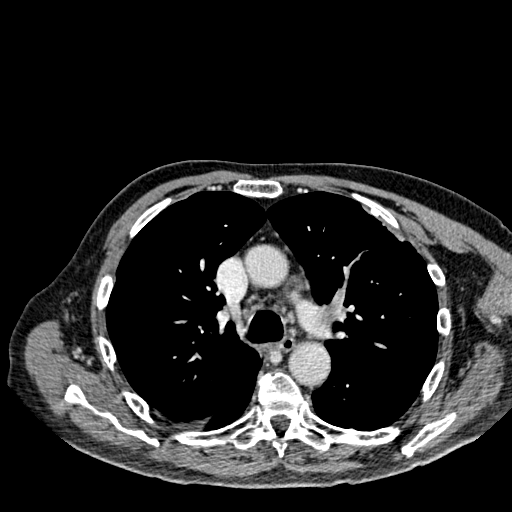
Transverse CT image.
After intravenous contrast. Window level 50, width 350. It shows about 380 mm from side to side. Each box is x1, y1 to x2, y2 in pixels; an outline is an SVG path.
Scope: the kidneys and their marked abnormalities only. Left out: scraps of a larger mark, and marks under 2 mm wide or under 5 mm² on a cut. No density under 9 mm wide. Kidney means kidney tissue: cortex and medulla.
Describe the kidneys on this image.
This slice is roughly 18 cm above the level of the kidney and shows no kidney.